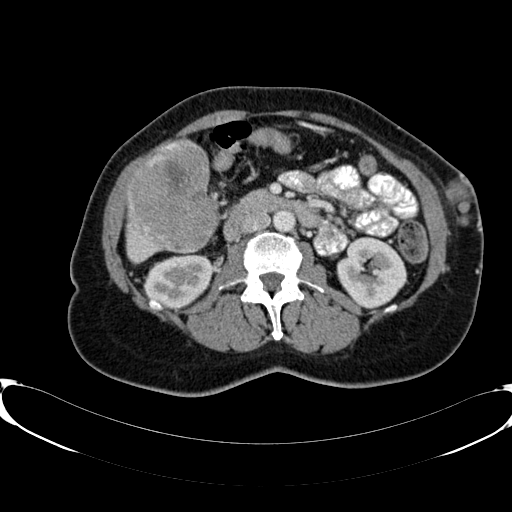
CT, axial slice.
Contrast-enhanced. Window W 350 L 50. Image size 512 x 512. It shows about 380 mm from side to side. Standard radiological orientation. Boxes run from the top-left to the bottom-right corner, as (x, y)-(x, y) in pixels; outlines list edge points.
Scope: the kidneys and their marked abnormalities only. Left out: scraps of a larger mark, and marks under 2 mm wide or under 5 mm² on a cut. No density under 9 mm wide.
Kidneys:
Right kidney (144, 254)-(215, 312), at the level of its lower pole. The left renal parenchyma is at (335, 235)-(409, 311).
No focal abnormality is marked in either kidney on this image.